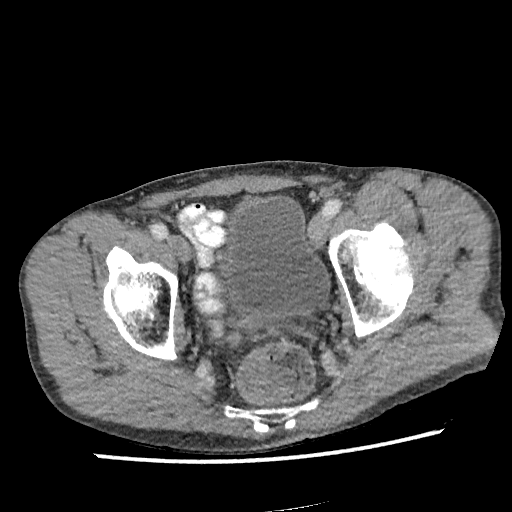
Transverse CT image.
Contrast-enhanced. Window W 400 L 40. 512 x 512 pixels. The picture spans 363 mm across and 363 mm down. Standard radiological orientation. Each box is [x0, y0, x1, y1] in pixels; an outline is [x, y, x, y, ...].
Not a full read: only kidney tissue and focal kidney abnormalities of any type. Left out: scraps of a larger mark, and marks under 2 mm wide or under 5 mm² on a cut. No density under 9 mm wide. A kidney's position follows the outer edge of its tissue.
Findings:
The slice lies below the level of the kidneys, by about 12 cm; no kidney tissue is cut.